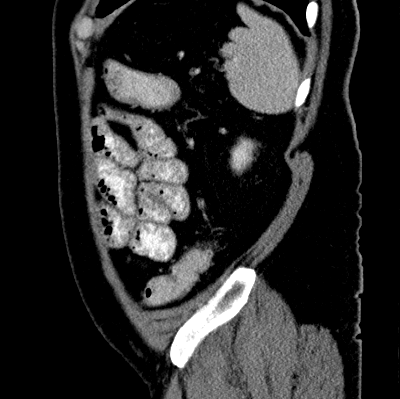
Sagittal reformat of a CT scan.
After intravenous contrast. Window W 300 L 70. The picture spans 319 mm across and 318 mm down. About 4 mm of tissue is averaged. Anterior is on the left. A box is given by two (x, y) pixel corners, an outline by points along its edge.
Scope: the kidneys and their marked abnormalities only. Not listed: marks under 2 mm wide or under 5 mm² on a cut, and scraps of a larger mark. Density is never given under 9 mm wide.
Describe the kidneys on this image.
Left kidney tissue: (230, 138)-(256, 173).
The left kidney shows no marked lesion here.